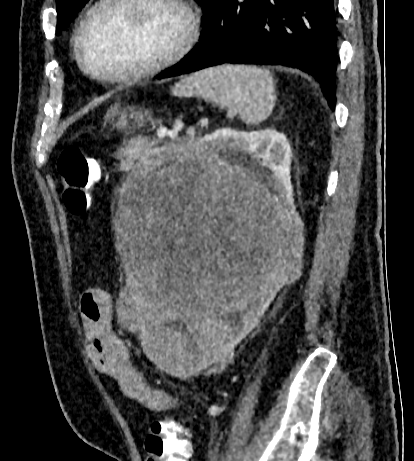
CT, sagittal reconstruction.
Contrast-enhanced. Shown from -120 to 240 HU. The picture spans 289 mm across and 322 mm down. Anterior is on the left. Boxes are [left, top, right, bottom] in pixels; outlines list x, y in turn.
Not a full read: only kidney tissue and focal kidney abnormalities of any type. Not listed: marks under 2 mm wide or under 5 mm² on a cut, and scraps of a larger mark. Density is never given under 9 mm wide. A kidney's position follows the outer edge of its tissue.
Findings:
Left kidney tissue: outline [222, 127, 230, 127, 235, 130, 244, 132, 256, 131, 261, 129, 273, 129, 287, 137, 292, 145, 290, 178, 293, 189, 293, 208, 290, 208, 284, 202, 271, 197, 268, 188, 262, 183, 257, 182, 257, 178, 249, 171, 227, 166, 226, 163, 221, 158, 219, 158, 212, 148, 208, 148, 204, 144, 199, 142, 201, 137, 210, 134].
The left kidney has a focal lesion of 170 x 135 mm, outline [178, 136, 200, 136, 201, 137, 199, 140, 208, 147, 214, 148, 219, 157, 222, 158, 227, 163, 228, 166, 237, 167, 243, 170, 250, 171, 252, 174, 255, 174, 258, 177, 256, 180, 258, 182, 263, 183, 269, 188, 272, 197, 280, 199, 283, 202, 286, 202, 290, 207, 293, 207, 298, 211, 305, 235, 302, 259, 302, 271, 300, 278, 295, 280, 293, 283, 287, 283, 280, 289, 268, 306, 263, 317, 235, 349, 233, 353, 232, 362, 212, 363, 201, 371, 197, 376, 194, 376, 190, 379, 181, 379, 160, 369, 143, 352, 140, 340, 136, 332, 133, 329, 125, 328, 124, 324, 117, 318, 118, 307, 123, 290, 127, 282, 128, 274, 124, 270, 125, 266, 123, 261, 119, 255, 119, 252, 115, 244, 115, 191, 121, 186, 127, 173, 131, 171, 134, 165, 142, 157, 143, 152, 147, 150, 149, 147, 164, 144]; average density 50 HU.